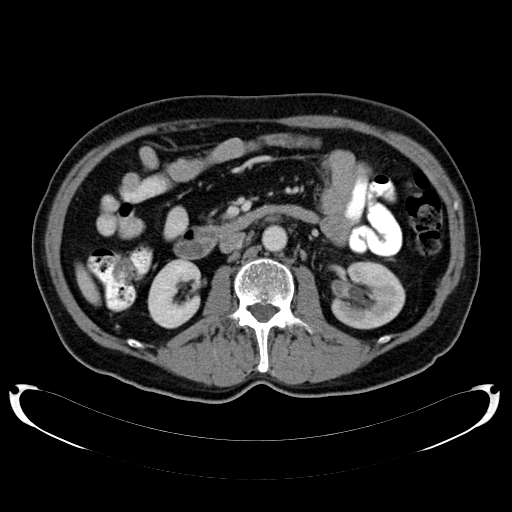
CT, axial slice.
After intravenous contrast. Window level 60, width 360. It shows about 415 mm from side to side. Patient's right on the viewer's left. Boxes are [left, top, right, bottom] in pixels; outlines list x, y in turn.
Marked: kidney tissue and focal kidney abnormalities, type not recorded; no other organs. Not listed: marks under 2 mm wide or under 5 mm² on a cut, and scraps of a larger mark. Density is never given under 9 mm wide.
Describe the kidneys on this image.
Right kidney tissue: outline [174, 260, 185, 260, 193, 264, 195, 268, 197, 266, 201, 278, 199, 278, 199, 281, 181, 281, 174, 289, 173, 300, 176, 303, 180, 304, 185, 299, 194, 299, 195, 299, 193, 297, 198, 295, 200, 298, 200, 305, 198, 310, 197, 309, 195, 313, 186, 322, 182, 324, 183, 325, 179, 325, 178, 327, 168, 329, 162, 327, 151, 315, 148, 300, 152, 286, 157, 276, 166, 266, 173, 263, 171, 261]. Left kidney tissue: outline [358, 262, 374, 262, 384, 265, 396, 276, 403, 288, 405, 289, 405, 305, 403, 306, 400, 313, 394, 320, 383, 324, 380, 327, 365, 329, 348, 326, 347, 324, 339, 321, 332, 311, 332, 302, 336, 299, 341, 299, 349, 303, 351, 306, 360, 308, 365, 308, 373, 304, 373, 293, 371, 292, 369, 287, 363, 284, 354, 283, 350, 279, 348, 274, 349, 266, 353, 263], at the level of its interpolar region.
[{"finding": "lesion in the left renal pelvis", "size": "14 x 12 mm", "density": "mean about 55 HU, hypodense to the adjacent parenchyma (90 HU)", "location": "[332, 278, 351, 295]"}]
The right kidney shows no marked focal lesion here.